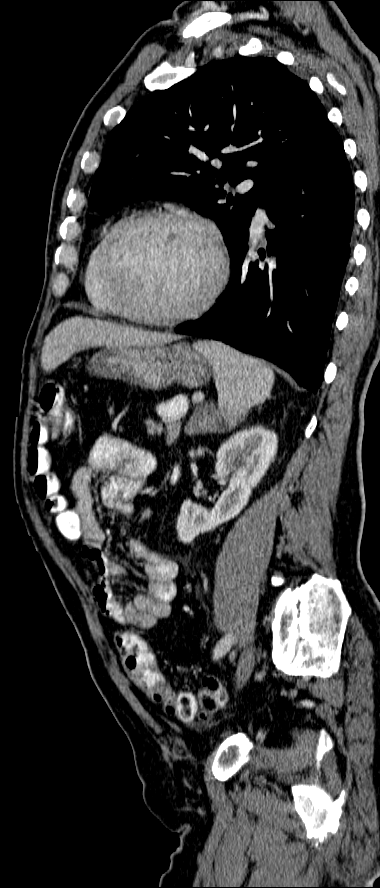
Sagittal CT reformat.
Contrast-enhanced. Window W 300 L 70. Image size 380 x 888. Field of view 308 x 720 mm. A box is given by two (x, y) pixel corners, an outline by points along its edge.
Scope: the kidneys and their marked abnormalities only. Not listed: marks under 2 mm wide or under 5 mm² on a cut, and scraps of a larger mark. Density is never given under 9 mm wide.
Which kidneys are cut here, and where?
Left kidney tissue: outline (253, 425) (262, 425) (275, 431) (278, 435) (278, 450) (276, 451) (275, 457) (272, 463) (270, 464) (269, 469) (263, 477) (263, 479) (260, 481) (257, 487) (254, 488) (251, 498) (247, 503) (247, 506) (237, 517) (221, 524) (212, 531) (208, 531) (200, 535) (193, 542) (180, 542) (178, 539) (177, 521) (181, 505) (186, 499) (204, 505) (208, 509) (210, 509) (216, 503) (217, 499) (228, 485) (227, 483) (217, 475) (216, 472) (217, 451) (222, 443) (225, 442) (236, 431) (240, 431) (244, 427) (250, 427).
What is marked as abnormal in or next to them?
No lesion is recorded in the left kidney on this cut.